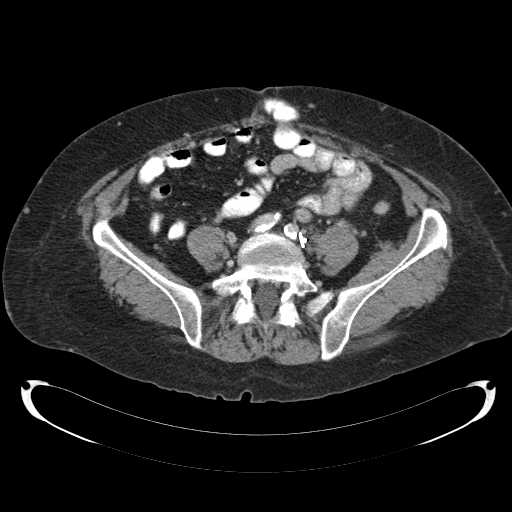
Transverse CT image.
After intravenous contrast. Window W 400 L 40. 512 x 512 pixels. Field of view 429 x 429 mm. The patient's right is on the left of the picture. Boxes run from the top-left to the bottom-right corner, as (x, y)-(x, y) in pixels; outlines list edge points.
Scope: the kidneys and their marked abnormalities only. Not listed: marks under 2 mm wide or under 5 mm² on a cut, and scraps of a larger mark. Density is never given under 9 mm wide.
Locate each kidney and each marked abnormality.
The slice lies below the level of the kidney, by about 6 cm; no kidney tissue is cut.